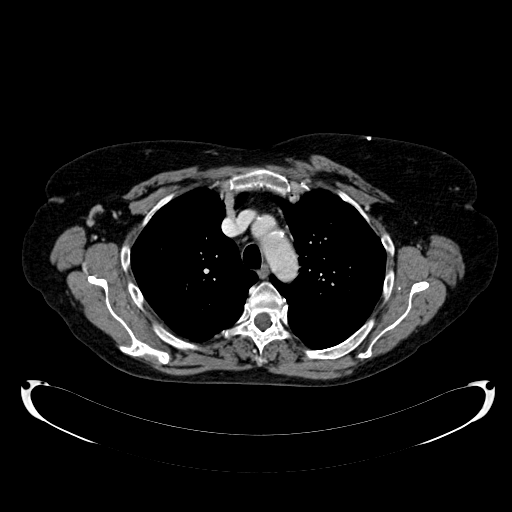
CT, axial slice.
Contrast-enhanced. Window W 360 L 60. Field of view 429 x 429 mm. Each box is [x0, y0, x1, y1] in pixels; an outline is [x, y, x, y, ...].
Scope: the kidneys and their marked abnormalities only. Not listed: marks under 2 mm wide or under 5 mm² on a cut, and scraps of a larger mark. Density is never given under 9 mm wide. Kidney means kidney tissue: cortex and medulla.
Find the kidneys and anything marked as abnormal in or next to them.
No kidney is on this slice, which lies about 18 cm above the level of the kidney.